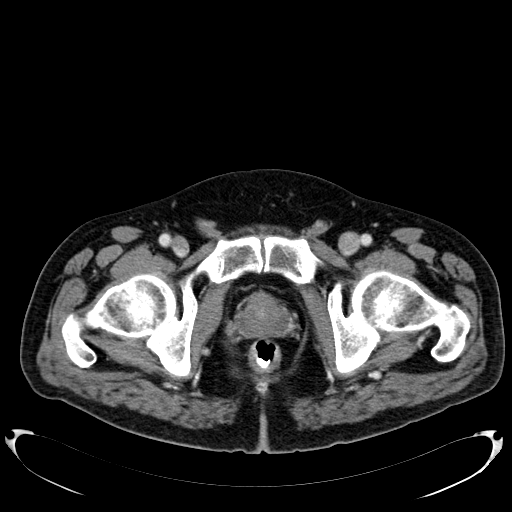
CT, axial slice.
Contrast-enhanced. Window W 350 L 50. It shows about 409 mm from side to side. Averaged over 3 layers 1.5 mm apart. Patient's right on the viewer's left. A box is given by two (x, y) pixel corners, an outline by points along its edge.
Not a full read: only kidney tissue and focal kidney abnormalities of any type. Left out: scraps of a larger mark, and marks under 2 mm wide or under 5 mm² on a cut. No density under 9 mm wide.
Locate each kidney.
The slice lies below the level of the kidneys, by about 20 cm; no kidney tissue is cut.
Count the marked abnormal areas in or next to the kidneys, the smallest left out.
None.